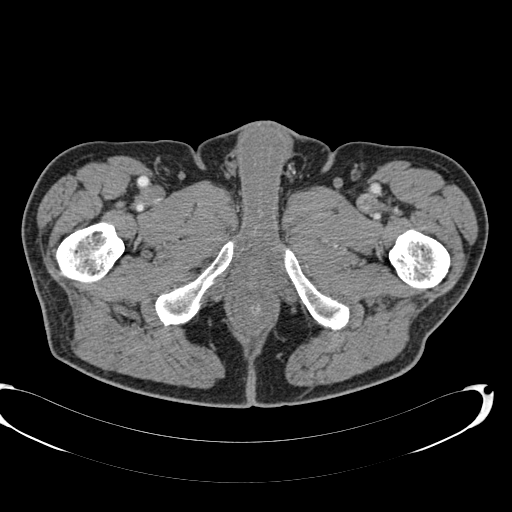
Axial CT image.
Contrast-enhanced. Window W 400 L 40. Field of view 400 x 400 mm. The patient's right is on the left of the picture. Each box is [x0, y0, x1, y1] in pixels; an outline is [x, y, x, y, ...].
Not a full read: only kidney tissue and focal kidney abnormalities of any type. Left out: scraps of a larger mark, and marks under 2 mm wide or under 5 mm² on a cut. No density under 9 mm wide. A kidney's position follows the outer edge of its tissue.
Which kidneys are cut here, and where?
No kidney is on this slice, which lies about 22 cm below the level of the kidney.
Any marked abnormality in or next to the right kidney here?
No.
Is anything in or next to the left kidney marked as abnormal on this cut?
No.